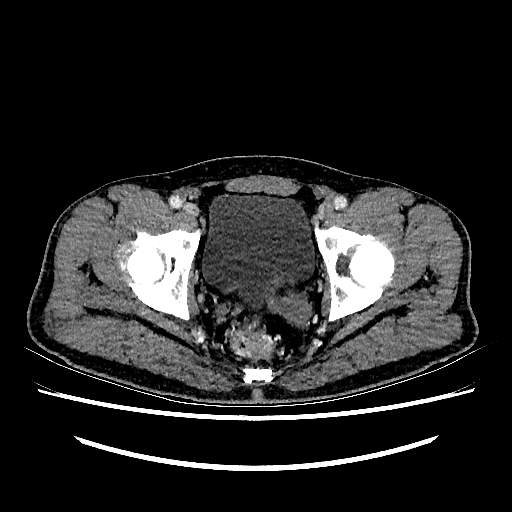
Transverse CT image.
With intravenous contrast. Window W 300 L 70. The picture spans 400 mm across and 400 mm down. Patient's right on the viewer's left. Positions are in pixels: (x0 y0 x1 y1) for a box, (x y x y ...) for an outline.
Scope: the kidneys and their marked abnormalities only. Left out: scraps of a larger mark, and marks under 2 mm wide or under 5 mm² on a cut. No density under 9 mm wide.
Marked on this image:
This slice is roughly 15 cm below the level of the kidneys and shows no kidney.